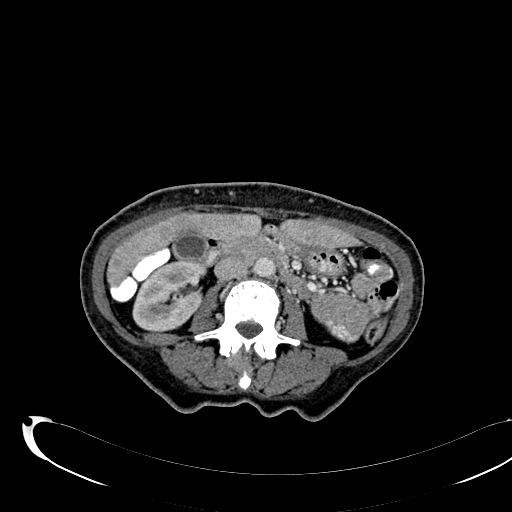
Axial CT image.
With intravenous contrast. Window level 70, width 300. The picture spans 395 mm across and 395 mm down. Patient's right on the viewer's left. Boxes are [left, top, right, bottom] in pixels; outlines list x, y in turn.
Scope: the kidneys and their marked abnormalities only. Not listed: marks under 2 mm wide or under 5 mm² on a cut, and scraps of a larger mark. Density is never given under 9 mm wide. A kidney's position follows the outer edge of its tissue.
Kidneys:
Right kidney [132, 260, 205, 332]; the slice crosses its middle third. This cut lies at the very end of the left kidney.
No focal abnormality is marked in the right kidney on this image.